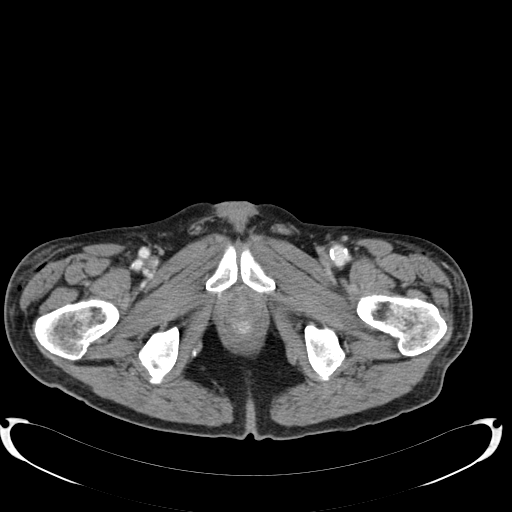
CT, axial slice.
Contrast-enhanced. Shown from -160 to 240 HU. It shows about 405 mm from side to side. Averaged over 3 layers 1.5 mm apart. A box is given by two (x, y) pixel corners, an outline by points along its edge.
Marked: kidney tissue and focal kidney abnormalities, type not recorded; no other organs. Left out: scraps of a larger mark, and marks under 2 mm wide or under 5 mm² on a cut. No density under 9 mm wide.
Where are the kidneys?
No kidney is on this slice, which lies roughly 19 cm below the level of the kidney.
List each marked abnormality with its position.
None.